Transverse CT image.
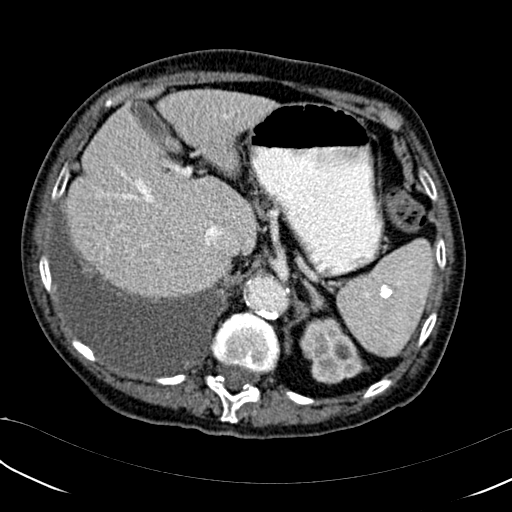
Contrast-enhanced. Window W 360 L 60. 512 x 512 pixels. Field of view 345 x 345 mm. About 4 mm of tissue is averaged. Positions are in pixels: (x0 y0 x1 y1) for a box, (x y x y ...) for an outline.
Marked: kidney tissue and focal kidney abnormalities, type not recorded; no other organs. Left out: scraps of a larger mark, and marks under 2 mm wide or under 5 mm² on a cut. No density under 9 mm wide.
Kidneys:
The right kidney is not seen on this cut. Left kidney tissue: (299 317 363 385); the slice crosses its upper pole.
13 mm abnormality of the left kidney, lateral part, at (333 343 352 362); attenuation near 15 HU, lower than the kidney tissue beside it (about 115 HU).